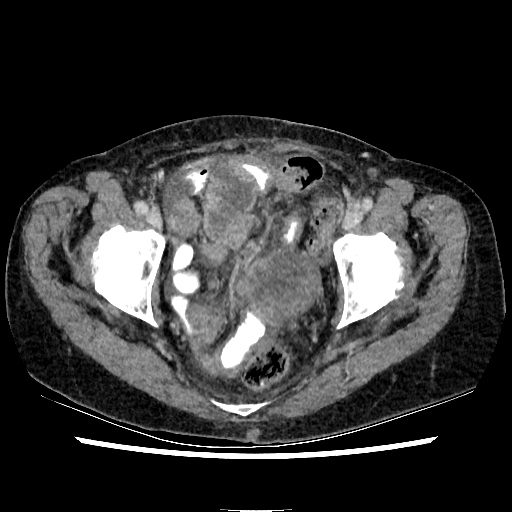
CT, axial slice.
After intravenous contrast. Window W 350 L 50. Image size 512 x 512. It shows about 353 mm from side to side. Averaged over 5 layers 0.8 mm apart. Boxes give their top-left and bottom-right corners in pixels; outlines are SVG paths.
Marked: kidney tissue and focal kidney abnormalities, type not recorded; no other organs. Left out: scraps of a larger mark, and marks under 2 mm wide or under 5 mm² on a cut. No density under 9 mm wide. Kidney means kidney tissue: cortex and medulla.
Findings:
This slice is roughly 14 cm below the level of the kidneys and shows no kidney.